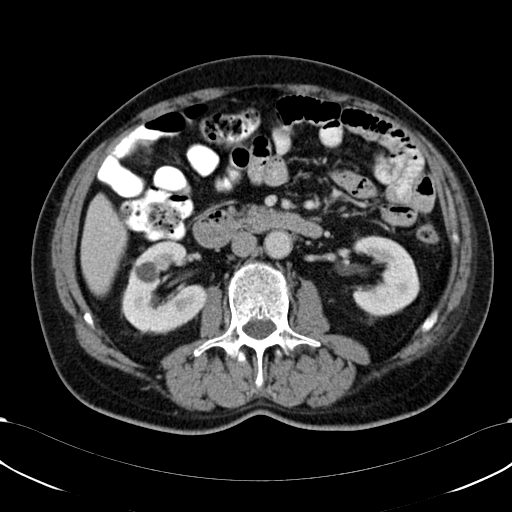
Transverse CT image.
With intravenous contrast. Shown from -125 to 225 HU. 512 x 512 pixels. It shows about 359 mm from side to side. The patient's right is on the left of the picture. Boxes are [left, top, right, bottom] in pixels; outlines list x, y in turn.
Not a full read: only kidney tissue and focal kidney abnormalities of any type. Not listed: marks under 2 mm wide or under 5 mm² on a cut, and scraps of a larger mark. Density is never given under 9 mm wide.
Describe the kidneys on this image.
Right kidney tissue: in two parts, outline [131, 271, 134, 271, 135, 276, 138, 279, 144, 282, 149, 283, 154, 282, 157, 280, 158, 281, 158, 285, 155, 288, 153, 296, 155, 307, 164, 304, 178, 291, 182, 290, 185, 287, 190, 287, 191, 285, 200, 285, 204, 288, 205, 301, 203, 307, 195, 317, 192, 318, 190, 321, 186, 322, 181, 327, 172, 329, 168, 332, 143, 332, 140, 329, 134, 327, 128, 321, 123, 311, 124, 294, 126, 293, 128, 282, 130, 281] and outline [161, 242, 175, 242, 176, 244, 180, 244, 185, 250, 184, 260, 174, 262, 173, 264, 169, 265, 165, 270, 159, 273, 157, 271, 154, 263, 151, 261, 147, 261, 141, 263, 136, 266, 135, 265, 135, 261, 148, 248, 153, 247, 154, 245, 160, 244], cut through its mid portion. Left kidney tissue: outline [367, 237, 381, 237, 396, 242, 408, 252, 409, 256, 414, 261, 416, 273, 418, 274, 419, 280, 418, 295, 411, 304, 407, 305, 401, 311, 395, 312, 394, 314, 369, 314, 364, 309, 359, 307, 357, 303, 354, 301, 354, 298, 352, 297, 352, 294, 360, 288, 362, 290, 374, 290, 379, 285, 384, 283, 384, 274, 386, 269, 385, 263, 375, 260, 373, 257, 364, 254, 363, 252, 355, 251, 355, 242, 360, 240, 361, 238], cut through its mid portion.
The right kidney has a lesion of 18 x 15 mm, anterolateral part, at [133, 260, 160, 284]; average density 15 HU, darker than the nearby kidney tissue (about 145 HU).
The left kidney shows no marked lesion here.